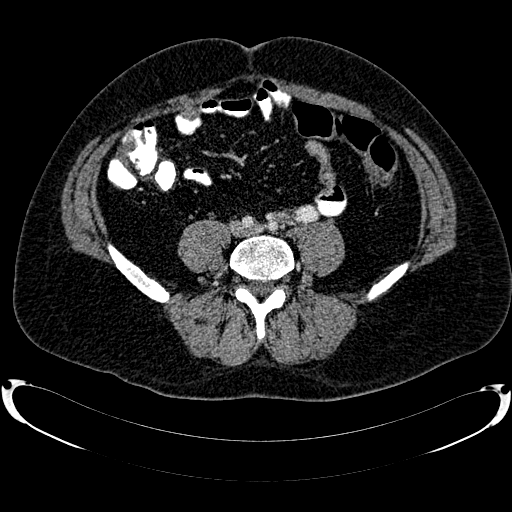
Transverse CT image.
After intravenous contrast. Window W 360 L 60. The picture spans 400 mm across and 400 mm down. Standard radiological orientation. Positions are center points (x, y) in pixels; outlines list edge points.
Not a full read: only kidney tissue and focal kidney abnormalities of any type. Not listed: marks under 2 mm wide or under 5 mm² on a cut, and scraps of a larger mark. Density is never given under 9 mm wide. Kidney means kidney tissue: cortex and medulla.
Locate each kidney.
This slice is roughly 4 cm below the level of the kidneys and shows no kidney.
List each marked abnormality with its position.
None.